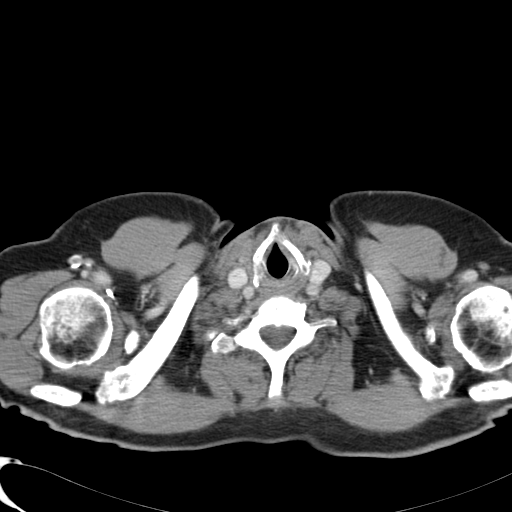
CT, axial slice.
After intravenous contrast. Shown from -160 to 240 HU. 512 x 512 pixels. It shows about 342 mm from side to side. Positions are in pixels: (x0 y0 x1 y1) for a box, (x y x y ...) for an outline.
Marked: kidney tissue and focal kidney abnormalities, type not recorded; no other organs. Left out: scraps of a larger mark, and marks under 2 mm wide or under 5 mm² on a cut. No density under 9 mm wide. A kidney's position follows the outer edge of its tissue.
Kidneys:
The slice lies above the level of the kidneys, by roughly 29 cm; no kidney tissue is cut.